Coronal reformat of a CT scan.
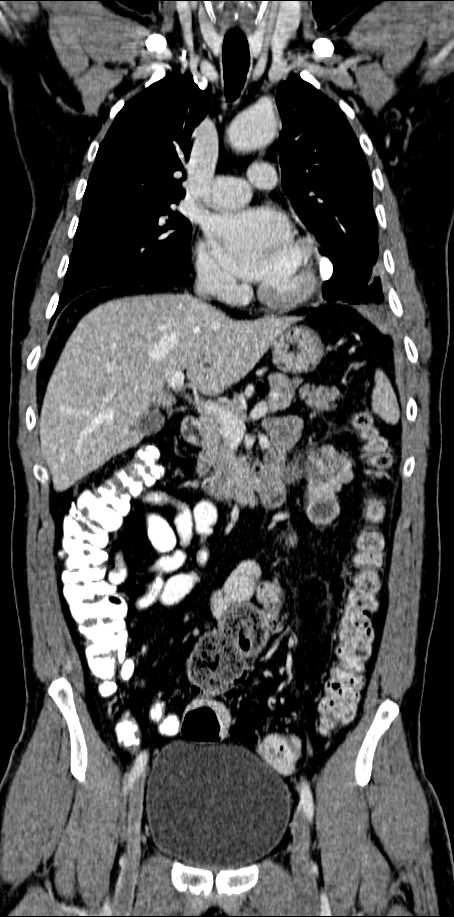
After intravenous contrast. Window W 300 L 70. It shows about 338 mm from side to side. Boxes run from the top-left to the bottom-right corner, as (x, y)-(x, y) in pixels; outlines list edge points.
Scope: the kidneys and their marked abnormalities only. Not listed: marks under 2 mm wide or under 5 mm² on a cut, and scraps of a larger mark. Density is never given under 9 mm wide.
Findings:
The right kidney is not seen on this cut. On the left, this cut meets only the focal abnormality; it joins the kidney tissue on other slices.
6.3 x 5.4 cm focal abnormality of the left kidney, outline (325, 443) (335, 448) (336, 453) (340, 457) (350, 458) (348, 460) (349, 461) (356, 462) (352, 469) (354, 477) (349, 482) (342, 485) (335, 497) (340, 506) (339, 515) (332, 521) (328, 528) (323, 528) (321, 526) (314, 526) (311, 524) (308, 515) (305, 511) (306, 504) (303, 496) (308, 485) (308, 481) (305, 479) (306, 475) (304, 474) (294, 484) (287, 484) (282, 479) (284, 472) (290, 468) (286, 466) (293, 458) (303, 459) (306, 456) (308, 448) (319, 447); attenuation near 75 HU.